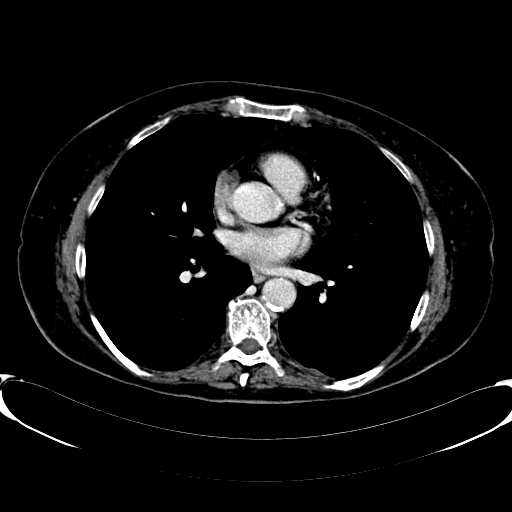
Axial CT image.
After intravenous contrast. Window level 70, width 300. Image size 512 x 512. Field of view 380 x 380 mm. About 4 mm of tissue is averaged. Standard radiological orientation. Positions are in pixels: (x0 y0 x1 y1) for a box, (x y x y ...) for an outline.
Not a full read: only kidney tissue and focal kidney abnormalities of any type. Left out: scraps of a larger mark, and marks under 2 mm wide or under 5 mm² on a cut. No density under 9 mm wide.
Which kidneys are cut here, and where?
The slice lies above the level of the kidney, by about 15 cm; no kidney tissue is cut.
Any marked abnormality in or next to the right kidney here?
No.
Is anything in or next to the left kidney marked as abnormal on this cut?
No.